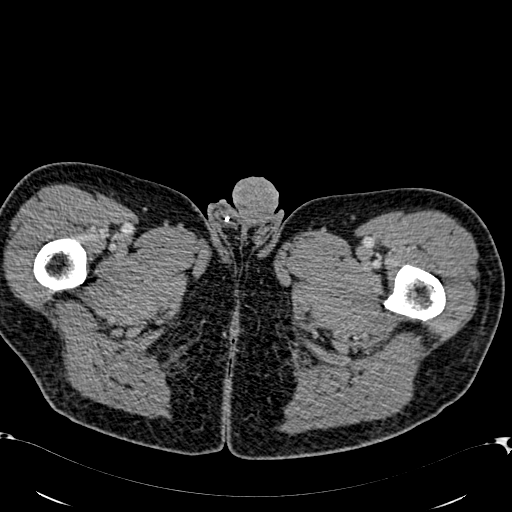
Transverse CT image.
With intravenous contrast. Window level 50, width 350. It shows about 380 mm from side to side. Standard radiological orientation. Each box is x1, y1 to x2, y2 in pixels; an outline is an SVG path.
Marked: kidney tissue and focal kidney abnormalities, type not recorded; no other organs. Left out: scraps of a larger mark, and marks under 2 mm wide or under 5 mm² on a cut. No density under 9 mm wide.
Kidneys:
This slice is about 19 cm below the level of the kidneys and shows no kidney.